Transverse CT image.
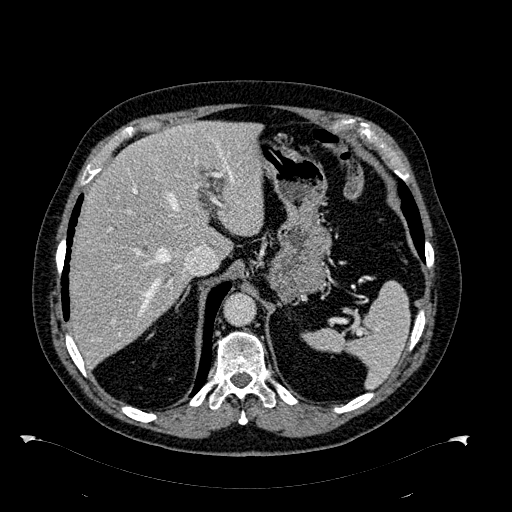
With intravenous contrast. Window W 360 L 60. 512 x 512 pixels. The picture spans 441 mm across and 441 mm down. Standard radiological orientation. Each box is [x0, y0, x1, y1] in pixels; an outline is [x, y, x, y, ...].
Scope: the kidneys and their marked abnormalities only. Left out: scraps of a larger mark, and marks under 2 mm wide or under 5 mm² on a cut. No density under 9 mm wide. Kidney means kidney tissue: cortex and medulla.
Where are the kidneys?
No kidney is on this slice, which lies less than 3 cm above the level of the kidneys.
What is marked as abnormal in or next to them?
None.